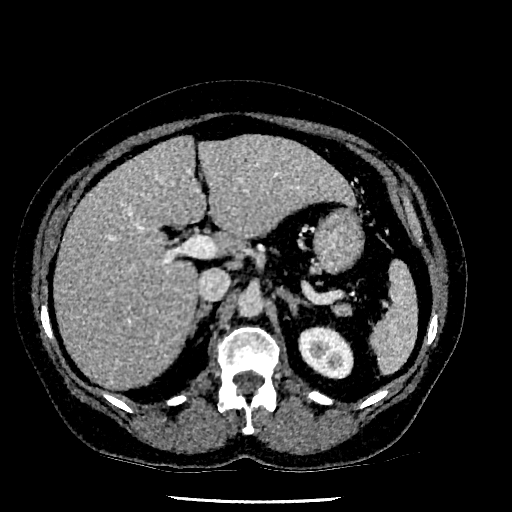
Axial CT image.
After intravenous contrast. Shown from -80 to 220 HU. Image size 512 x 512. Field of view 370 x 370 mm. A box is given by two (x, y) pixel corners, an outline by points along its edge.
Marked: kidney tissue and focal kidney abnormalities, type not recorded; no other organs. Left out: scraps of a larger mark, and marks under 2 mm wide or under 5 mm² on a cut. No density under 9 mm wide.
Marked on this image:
No right kidney on this image. Left kidney (298, 326)-(356, 380), at the level of its upper pole.
The left kidney shows no marked focal abnormality here.